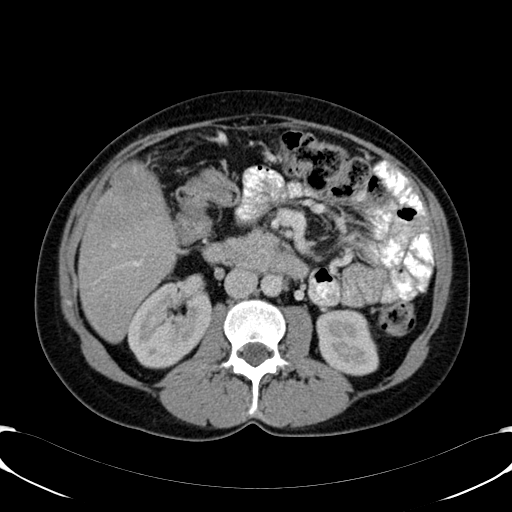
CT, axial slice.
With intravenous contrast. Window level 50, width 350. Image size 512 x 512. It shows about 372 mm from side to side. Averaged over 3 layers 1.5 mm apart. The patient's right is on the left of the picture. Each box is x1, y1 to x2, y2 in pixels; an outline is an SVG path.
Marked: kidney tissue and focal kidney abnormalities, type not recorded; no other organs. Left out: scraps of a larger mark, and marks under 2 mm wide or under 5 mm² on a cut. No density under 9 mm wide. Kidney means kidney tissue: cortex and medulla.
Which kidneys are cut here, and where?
Right kidney tissue: x1=126 y1=282 x2=214 y2=370, at the level of its middle third. Left kidney x1=313 y1=309 x2=381 y2=377, at the level of its lower third.
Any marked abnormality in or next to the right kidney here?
No. No focal abnormality is recorded in the right kidney on this cut.
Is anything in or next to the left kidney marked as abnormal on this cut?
No. No focal abnormality is recorded in the left kidney on this cut.